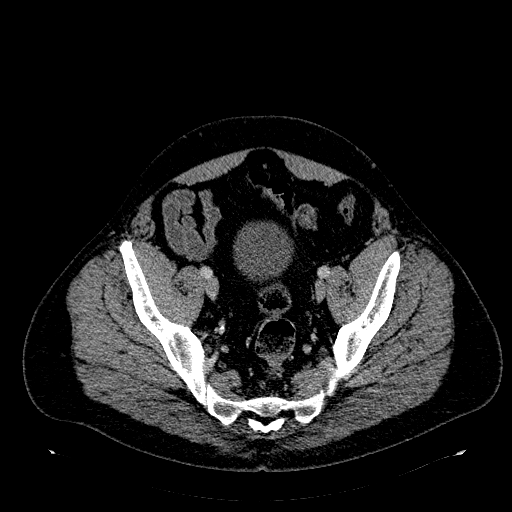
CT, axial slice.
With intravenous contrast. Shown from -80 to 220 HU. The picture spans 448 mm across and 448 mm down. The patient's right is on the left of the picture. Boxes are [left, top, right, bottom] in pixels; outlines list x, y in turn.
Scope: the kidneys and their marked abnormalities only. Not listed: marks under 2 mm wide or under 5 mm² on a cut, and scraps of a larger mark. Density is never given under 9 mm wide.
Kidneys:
This slice is about 14 cm below the level of the kidneys and shows no kidney.